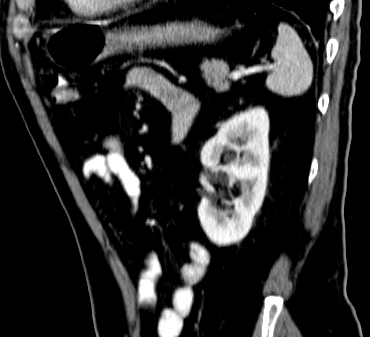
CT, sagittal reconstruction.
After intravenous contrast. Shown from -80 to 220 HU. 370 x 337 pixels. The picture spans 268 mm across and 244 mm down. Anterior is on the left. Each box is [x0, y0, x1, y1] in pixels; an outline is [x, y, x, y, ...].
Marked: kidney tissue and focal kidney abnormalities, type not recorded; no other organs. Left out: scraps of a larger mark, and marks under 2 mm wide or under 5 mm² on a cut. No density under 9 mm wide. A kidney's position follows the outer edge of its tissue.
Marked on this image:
Left kidney [196, 106, 272, 248].
No focal abnormality is recorded in the left kidney on this cut.